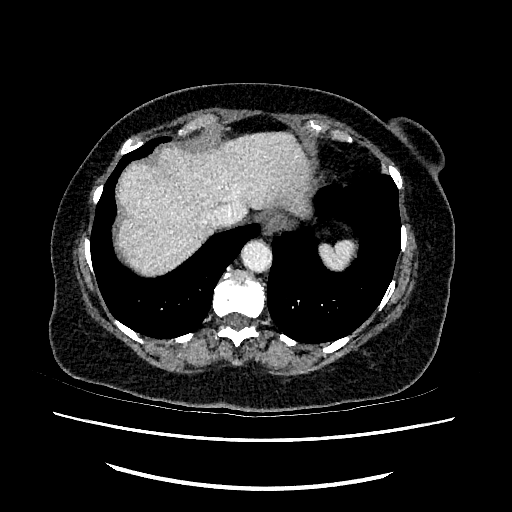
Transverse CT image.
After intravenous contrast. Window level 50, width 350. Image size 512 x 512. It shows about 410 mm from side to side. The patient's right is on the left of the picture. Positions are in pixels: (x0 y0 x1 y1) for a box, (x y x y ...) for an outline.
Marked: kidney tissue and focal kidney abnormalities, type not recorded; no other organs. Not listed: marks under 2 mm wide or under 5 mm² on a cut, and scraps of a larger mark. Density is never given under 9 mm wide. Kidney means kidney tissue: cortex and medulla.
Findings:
This slice is about 4 cm above the level of the kidneys and shows no kidney.